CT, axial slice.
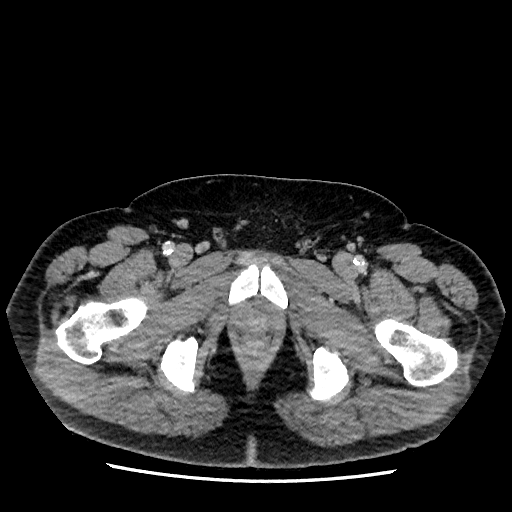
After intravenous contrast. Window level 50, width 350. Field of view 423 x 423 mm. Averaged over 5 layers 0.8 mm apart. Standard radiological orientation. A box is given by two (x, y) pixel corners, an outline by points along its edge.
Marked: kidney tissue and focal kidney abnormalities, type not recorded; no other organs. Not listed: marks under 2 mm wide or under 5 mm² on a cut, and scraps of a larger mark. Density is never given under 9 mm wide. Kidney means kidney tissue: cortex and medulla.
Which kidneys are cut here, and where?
This slice is about 17 cm below the level of the kidneys and shows no kidney.
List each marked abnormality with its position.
None.